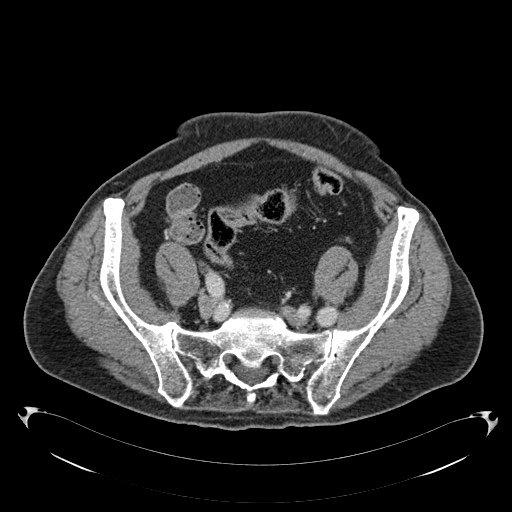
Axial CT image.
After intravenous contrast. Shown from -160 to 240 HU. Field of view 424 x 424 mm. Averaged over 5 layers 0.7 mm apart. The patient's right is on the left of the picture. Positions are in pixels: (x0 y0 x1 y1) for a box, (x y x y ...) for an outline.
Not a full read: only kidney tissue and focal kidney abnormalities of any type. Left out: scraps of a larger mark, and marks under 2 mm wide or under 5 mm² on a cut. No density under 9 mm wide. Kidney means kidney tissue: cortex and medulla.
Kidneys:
No kidney is on this slice, which lies roughly 8 cm below the level of the kidney.